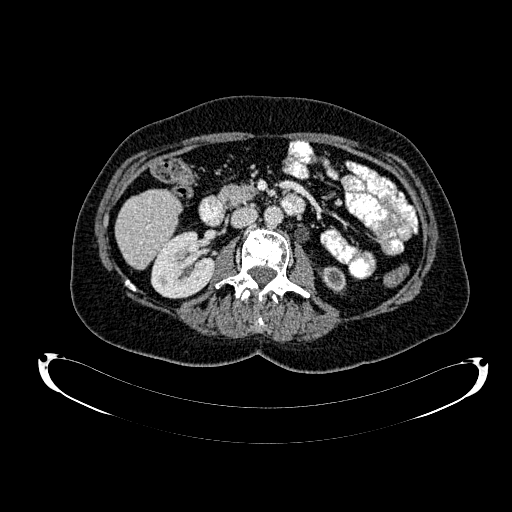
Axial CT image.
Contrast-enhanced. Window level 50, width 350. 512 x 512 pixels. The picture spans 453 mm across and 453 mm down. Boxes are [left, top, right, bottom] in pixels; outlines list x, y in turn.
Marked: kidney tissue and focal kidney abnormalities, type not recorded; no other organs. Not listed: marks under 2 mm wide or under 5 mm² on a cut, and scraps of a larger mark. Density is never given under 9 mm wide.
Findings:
Right kidney tissue: [149, 230, 217, 300]. The left renal parenchyma is at [322, 265, 347, 292], cut through its lower pole.
No lesion is recorded in either kidney on this cut.